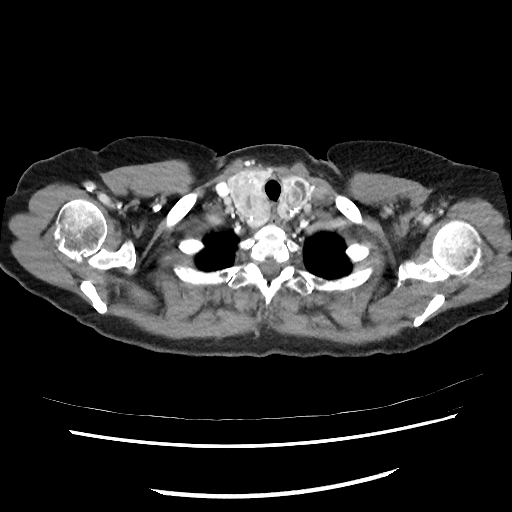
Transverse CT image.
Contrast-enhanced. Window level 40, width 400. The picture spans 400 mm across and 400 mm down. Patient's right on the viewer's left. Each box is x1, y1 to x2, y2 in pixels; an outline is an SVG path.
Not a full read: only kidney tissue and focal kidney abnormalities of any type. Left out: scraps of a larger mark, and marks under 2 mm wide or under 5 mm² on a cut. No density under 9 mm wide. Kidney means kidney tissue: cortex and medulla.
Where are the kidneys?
The slice lies above the level of the kidneys, by roughly 24 cm; no kidney tissue is cut.
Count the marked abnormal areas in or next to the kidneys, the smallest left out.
None.